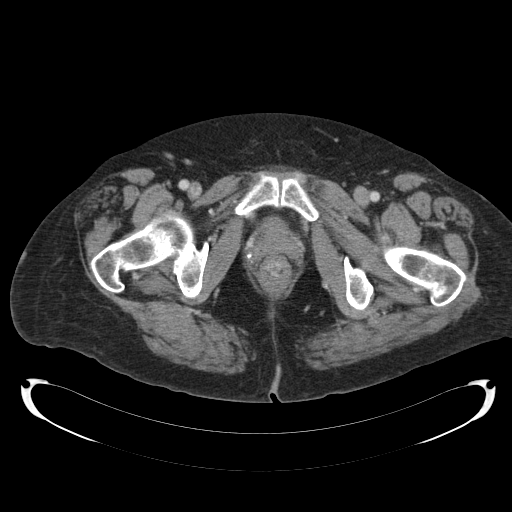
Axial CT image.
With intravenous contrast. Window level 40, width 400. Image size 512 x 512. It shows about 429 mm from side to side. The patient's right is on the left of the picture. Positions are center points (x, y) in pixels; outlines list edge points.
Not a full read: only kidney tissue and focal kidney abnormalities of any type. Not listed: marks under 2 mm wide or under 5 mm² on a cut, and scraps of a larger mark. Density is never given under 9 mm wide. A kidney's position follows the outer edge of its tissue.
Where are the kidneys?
This slice is roughly 19 cm below the level of the kidney and shows no kidney.
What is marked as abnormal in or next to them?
None.